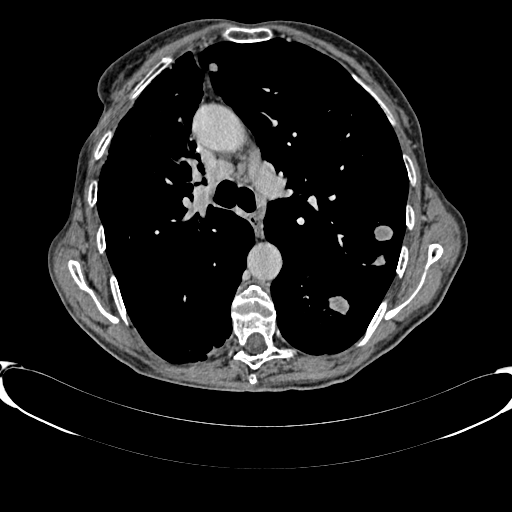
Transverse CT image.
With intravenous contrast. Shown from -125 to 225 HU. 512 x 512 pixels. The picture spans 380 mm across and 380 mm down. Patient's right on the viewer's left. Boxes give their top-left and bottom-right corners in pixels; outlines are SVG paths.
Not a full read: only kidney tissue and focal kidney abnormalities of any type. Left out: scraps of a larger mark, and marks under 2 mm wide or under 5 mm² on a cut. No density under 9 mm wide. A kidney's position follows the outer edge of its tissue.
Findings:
This slice is roughly 12 cm above the level of the kidneys and shows no kidney.